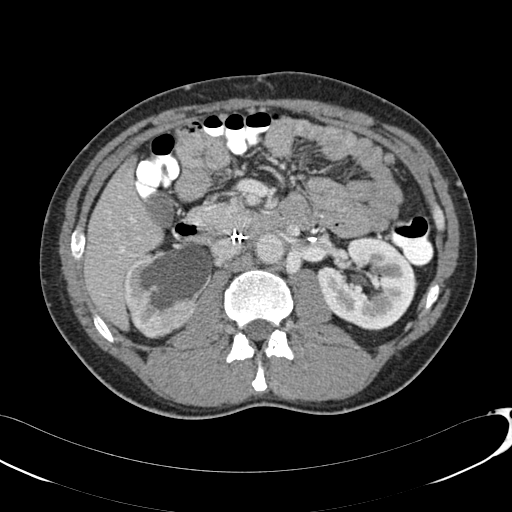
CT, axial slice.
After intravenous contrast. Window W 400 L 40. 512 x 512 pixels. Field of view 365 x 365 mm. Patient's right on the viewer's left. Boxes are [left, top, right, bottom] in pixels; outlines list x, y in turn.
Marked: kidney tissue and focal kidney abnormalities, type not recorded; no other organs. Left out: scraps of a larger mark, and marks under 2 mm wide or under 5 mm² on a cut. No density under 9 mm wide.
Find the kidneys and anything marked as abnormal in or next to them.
Right kidney tissue: outline [143, 257, 153, 258, 153, 263, 144, 270, 141, 280, 143, 287, 151, 294, 150, 300, 156, 308, 166, 309, 174, 304, 185, 302, 193, 303, 194, 305, 194, 309, 190, 317, 188, 318, 187, 322, 179, 329, 172, 331, 163, 337, 147, 337, 136, 327, 136, 324, 131, 316, 125, 299, 125, 275, 128, 269, 137, 260, 141, 260], at the level of its mid portion. Left kidney tissue: outline [361, 238, 373, 238, 374, 240, 386, 241, 387, 243, 393, 245, 414, 269, 415, 293, 414, 297, 412, 298, 410, 306, 396, 323, 390, 325, 389, 327, 381, 328, 380, 330, 370, 330, 369, 328, 363, 328, 360, 325, 351, 323, 350, 321, 337, 316, 328, 306, 327, 301, 325, 300, 323, 289, 321, 288, 320, 279, 318, 278, 318, 272, 321, 269, 334, 269, 335, 271, 345, 276, 346, 282, 349, 285, 351, 285, 349, 286, 349, 287, 361, 289, 364, 295, 374, 297, 379, 292, 380, 290, 379, 289, 381, 281, 379, 275, 378, 274, 376, 276, 373, 273, 373, 269, 369, 265, 356, 265, 356, 263, 352, 260, 351, 256, 349, 255, 348, 251, 349, 244, 352, 241, 360, 240], cut through its mid portion.
No lesion is recorded in either kidney on this cut.